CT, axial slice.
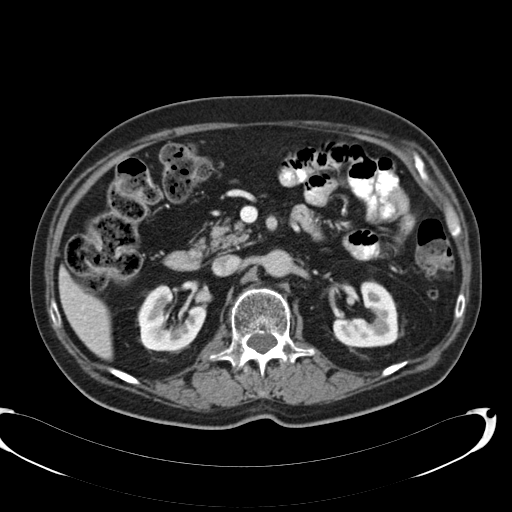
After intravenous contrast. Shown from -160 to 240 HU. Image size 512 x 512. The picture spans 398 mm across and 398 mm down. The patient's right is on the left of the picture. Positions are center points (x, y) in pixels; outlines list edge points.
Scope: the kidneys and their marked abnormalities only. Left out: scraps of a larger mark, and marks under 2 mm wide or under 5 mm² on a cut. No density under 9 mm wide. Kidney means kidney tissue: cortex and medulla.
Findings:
Right kidney tissue: outline (160, 286) (166, 286) (170, 289) (173, 294) (173, 301) (165, 308) (166, 320) (164, 324) (170, 330) (178, 326) (188, 319) (190, 308) (202, 306) (206, 312) (206, 318) (203, 326) (193, 341) (190, 344) (180, 349) (176, 349) (174, 351) (149, 350) (146, 348) (140, 338) (138, 315) (141, 307) (147, 296) (155, 288). Left kidney tissue: outline (364, 282) (375, 282) (381, 285) (390, 294) (395, 303) (397, 311) (398, 330) (397, 339) (391, 344) (373, 347) (350, 346) (340, 342) (333, 331) (333, 323) (337, 319) (346, 319) (350, 321) (353, 319) (363, 319) (370, 324) (373, 321) (373, 314) (369, 310) (366, 310) (364, 305) (363, 295) (361, 291) (361, 285); the slice crosses its middle third.
No focal lesion is recorded in either kidney on this cut.